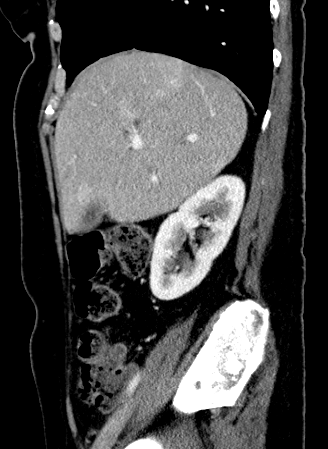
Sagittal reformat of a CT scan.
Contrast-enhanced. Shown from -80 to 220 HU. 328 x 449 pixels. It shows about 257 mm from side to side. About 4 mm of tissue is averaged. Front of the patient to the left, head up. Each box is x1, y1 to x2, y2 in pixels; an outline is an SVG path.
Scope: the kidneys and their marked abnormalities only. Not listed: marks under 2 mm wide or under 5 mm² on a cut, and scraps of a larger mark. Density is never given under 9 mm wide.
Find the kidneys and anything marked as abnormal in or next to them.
Right kidney tissue: outline M223 176L237 177L242 181V183L245 186V197L241 215L235 225L234 230L226 246L214 259L207 273L194 288L174 299L162 300L158 298L153 294L151 290L150 269L154 247L161 226L168 218L180 209V207L191 195L201 190L214 180Z.
No focal abnormality is marked in the right kidney on this image.